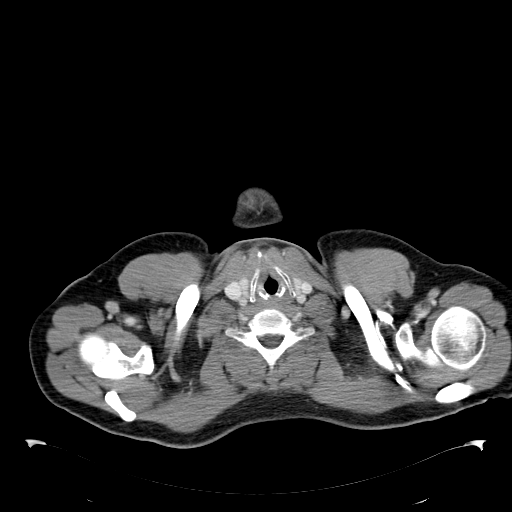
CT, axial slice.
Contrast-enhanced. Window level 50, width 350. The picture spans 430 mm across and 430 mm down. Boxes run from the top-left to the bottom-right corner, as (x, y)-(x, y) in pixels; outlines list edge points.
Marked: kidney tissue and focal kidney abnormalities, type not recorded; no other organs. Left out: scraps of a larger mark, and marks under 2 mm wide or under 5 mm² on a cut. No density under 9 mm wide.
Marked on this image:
No kidney is on this slice, which lies about 28 cm above the level of the kidneys.